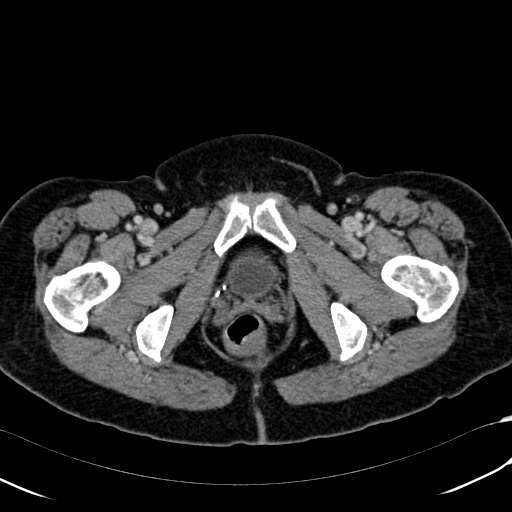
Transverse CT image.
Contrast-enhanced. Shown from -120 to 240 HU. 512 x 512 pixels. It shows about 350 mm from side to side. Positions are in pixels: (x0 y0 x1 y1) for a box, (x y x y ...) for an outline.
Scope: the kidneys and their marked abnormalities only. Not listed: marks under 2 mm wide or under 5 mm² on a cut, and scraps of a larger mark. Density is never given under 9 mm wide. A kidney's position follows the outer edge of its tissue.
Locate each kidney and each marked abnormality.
This slice is roughly 18 cm below the level of the kidneys and shows no kidney.